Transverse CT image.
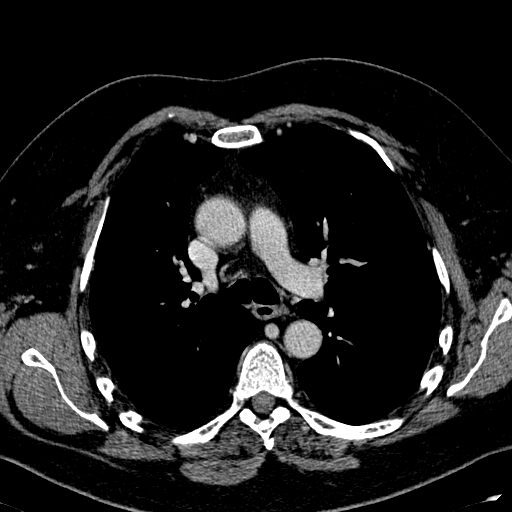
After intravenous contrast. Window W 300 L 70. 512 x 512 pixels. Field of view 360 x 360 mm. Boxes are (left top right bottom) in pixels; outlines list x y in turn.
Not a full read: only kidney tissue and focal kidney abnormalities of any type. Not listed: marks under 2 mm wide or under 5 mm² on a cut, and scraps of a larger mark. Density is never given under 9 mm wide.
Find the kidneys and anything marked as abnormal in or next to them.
The slice lies above the level of the kidneys, by roughly 17 cm; no kidney tissue is cut.